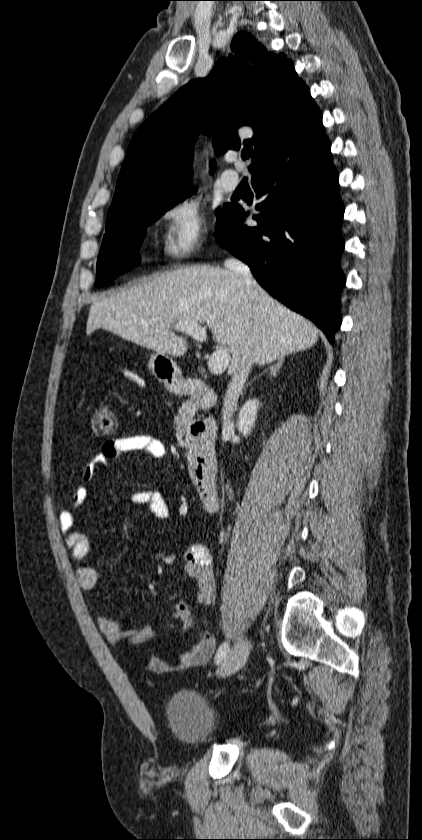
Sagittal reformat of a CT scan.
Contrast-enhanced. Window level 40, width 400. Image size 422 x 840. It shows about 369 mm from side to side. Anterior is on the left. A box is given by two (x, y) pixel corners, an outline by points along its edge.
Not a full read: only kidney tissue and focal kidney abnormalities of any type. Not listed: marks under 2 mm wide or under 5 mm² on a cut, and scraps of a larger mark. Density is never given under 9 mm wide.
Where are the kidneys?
Right kidney tissue: outline (250, 399) (256, 399) (259, 401) (260, 406) (257, 411) (256, 420) (254, 423) (253, 430) (248, 435) (244, 435) (239, 430) (241, 410) (245, 405) (245, 403).
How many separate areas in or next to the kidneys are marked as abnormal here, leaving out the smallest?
None.
No focal abnormality is marked in the right kidney on this image.